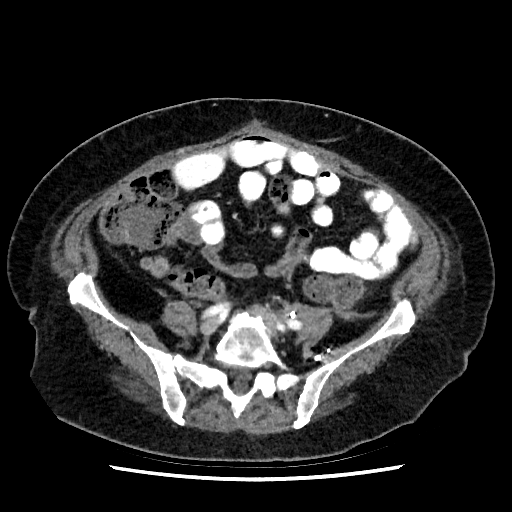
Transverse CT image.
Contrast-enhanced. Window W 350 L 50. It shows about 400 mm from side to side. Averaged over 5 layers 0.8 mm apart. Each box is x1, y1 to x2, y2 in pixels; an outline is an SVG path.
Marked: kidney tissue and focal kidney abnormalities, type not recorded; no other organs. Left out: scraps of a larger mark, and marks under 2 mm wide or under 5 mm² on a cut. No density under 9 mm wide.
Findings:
The slice lies below the level of the kidneys, by roughly 4 cm; no kidney tissue is cut.